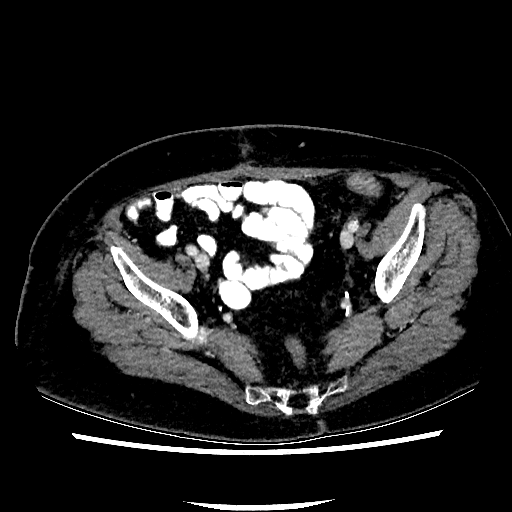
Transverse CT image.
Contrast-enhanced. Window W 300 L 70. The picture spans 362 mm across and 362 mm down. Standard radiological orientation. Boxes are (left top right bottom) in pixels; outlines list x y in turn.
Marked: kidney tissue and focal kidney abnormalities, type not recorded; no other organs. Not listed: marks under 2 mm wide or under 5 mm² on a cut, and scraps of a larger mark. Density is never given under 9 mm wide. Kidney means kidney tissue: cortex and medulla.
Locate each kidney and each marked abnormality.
This slice is roughly 10 cm below the level of the kidneys and shows no kidney.